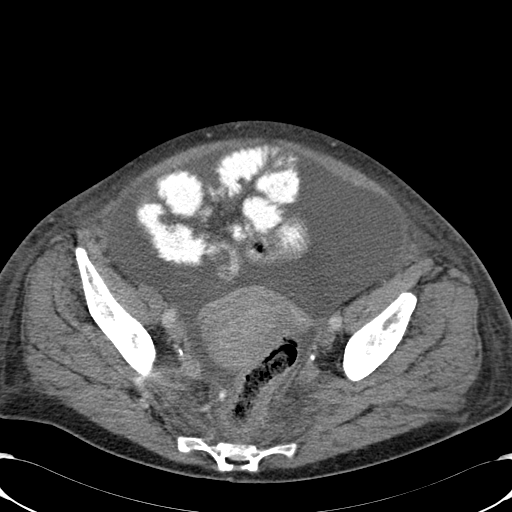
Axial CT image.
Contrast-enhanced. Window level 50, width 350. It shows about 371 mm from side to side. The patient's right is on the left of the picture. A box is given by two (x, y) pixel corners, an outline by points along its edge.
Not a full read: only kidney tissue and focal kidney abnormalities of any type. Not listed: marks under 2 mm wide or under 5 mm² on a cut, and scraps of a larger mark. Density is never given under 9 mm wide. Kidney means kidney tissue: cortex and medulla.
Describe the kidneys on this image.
The slice lies below the level of the kidneys, by roughly 10 cm; no kidney tissue is cut.